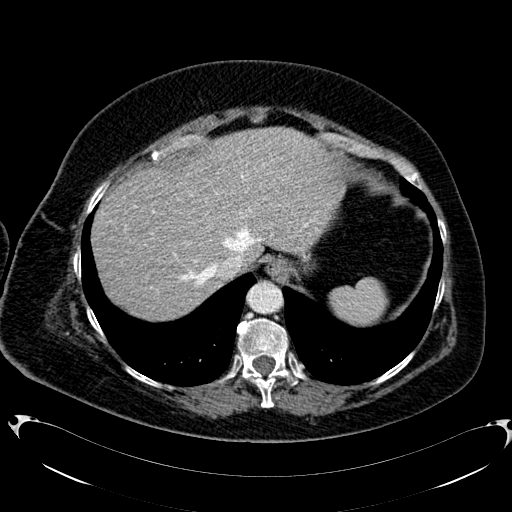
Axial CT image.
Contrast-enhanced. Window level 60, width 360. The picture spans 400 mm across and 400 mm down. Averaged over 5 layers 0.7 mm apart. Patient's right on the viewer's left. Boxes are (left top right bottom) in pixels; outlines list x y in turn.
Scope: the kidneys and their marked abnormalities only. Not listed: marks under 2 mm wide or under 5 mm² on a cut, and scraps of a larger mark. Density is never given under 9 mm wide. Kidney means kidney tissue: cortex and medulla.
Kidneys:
This slice is about 5 cm above the level of the kidneys and shows no kidney.